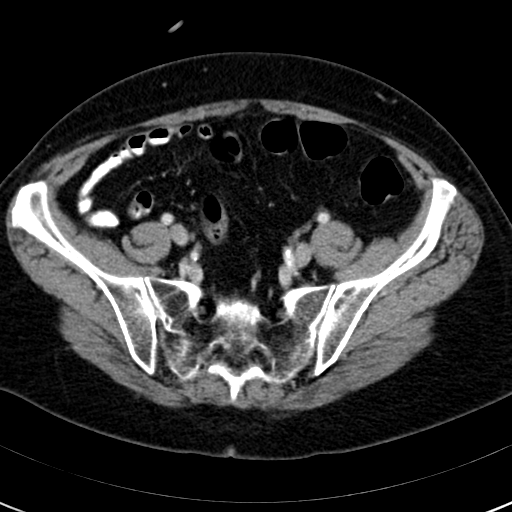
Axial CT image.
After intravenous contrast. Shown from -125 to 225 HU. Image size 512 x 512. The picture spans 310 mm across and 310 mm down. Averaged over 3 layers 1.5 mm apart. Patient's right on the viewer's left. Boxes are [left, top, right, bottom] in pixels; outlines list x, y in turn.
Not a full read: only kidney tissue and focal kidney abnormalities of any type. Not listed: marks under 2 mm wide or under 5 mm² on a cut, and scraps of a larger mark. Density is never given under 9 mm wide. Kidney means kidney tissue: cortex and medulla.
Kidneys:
This slice is about 12 cm below the level of the kidneys and shows no kidney.